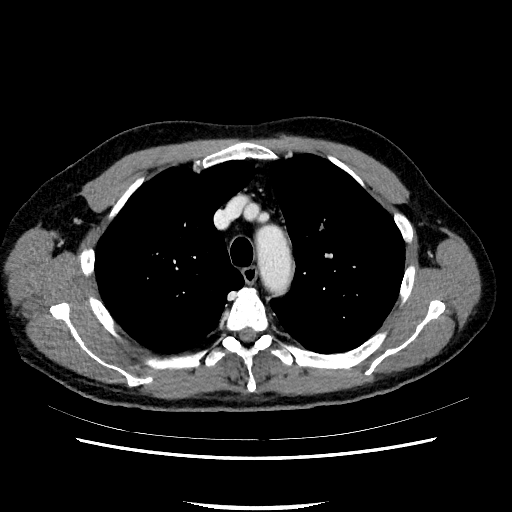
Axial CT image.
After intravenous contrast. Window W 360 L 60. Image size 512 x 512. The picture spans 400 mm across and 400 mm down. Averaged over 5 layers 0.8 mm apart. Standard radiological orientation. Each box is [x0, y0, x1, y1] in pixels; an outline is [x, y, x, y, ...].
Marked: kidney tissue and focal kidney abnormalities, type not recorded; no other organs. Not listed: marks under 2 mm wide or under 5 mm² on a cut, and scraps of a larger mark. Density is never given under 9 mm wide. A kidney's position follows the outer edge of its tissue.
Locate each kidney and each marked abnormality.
No kidney is on this slice, which lies roughly 20 cm above the level of the kidneys.